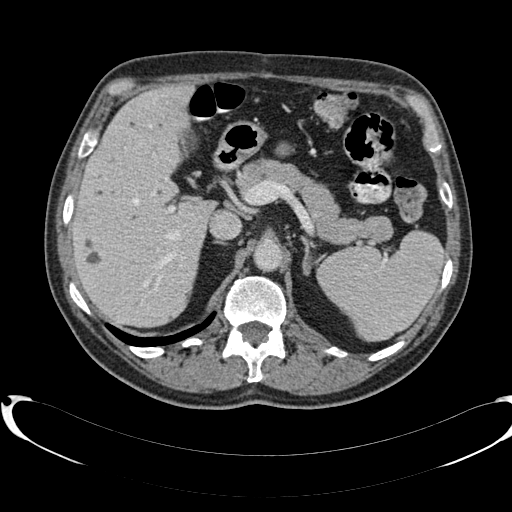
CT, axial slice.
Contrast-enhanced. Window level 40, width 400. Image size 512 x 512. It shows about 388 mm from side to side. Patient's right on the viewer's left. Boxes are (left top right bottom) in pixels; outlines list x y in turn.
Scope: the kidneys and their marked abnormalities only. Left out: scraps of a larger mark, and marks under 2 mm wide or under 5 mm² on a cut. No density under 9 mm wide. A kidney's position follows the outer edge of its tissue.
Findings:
No kidney is on this slice, which lies less than 3 cm above the level of the kidneys.